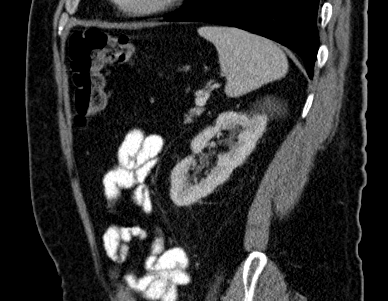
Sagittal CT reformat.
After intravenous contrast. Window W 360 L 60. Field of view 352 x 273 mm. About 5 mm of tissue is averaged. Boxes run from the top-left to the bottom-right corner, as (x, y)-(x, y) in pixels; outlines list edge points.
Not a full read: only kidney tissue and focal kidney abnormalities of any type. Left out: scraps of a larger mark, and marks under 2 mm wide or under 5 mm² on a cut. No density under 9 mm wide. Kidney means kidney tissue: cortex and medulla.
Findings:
Left kidney tissue: outline (227, 111) (242, 112) (251, 118) (258, 115) (265, 115) (267, 117) (266, 129) (264, 133) (258, 140) (254, 151) (232, 172) (225, 181) (209, 195) (194, 203) (177, 206) (172, 201) (170, 195) (172, 172) (178, 163) (185, 157) (190, 156) (192, 154) (191, 142) (193, 137) (203, 131) (208, 126) (213, 126) (215, 124) (216, 119).
12 x 9 mm lesion of the left kidney, at (247, 104)-(261, 118). The left kidney has a lesion of 24 x 19 mm, posterior part, outline (268, 97) (272, 100) (274, 100) (275, 102) (277, 102) (278, 105) (281, 104) (285, 110) (282, 111) (280, 115) (276, 112) (275, 112) (274, 116) (267, 118) (265, 115) (263, 115) (263, 113) (258, 108) (259, 104) (261, 105) (265, 100) (265, 98); mean about -5 HU, near water density, darker than the nearby kidney tissue (about 100 HU).
Summary: two separate marked areas; the largest, on the left, measures 24 x 19 mm.